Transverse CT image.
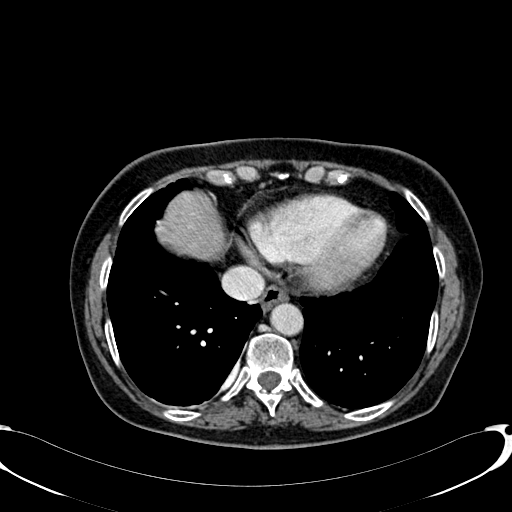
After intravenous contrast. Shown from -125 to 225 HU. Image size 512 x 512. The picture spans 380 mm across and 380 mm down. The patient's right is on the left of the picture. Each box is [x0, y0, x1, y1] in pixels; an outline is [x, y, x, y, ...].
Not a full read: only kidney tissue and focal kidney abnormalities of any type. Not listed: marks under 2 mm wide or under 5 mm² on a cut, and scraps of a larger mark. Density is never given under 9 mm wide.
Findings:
No kidney is on this slice, which lies about 6 cm above the level of the kidneys.